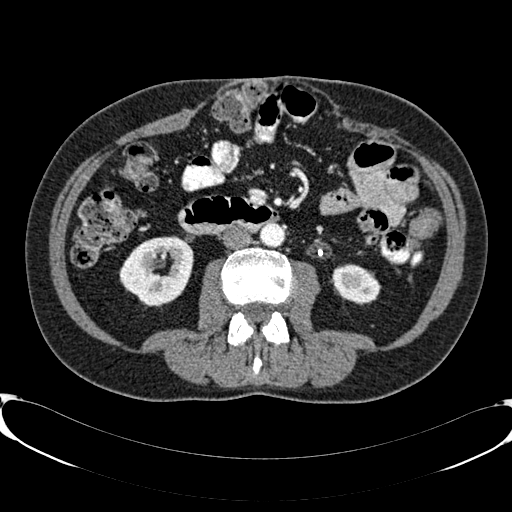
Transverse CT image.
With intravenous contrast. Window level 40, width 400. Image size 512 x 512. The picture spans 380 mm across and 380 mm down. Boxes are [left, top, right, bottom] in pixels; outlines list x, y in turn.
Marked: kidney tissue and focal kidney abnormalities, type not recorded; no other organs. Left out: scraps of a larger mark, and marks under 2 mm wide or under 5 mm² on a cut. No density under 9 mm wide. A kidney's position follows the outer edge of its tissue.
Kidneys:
The right renal parenchyma is at [118, 235, 196, 308]. The left renal parenchyma is at [331, 262, 382, 305]; the slice crosses its lower third.
No abnormality is recorded in either kidney on this cut.